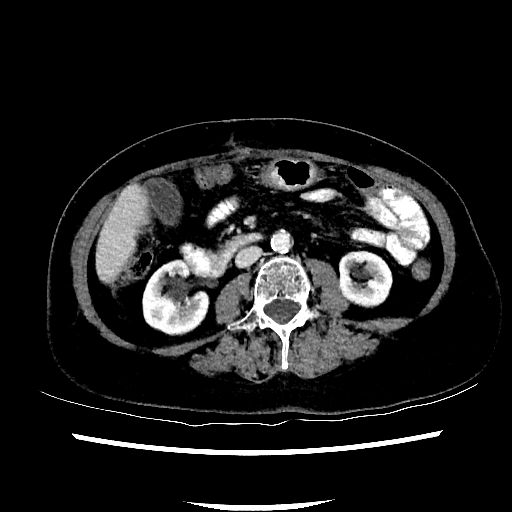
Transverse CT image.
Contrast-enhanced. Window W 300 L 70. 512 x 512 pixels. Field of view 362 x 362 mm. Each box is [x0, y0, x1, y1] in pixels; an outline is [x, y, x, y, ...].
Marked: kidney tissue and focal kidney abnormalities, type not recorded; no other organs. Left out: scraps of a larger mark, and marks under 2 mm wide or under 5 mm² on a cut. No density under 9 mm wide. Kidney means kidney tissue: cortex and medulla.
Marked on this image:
Right kidney [140, 258, 210, 336]. The left renal parenchyma is at [337, 250, 394, 307]; the slice crosses its lower pole.
No lesion is recorded in either kidney on this cut.